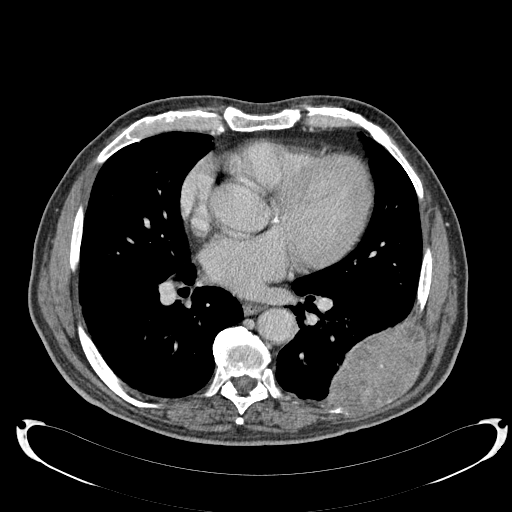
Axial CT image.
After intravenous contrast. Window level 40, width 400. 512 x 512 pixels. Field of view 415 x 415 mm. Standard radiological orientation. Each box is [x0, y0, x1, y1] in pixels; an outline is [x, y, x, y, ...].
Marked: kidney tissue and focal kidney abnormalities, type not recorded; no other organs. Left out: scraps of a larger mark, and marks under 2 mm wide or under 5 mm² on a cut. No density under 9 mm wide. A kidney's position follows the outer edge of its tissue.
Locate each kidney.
This slice is roughly 15 cm above the level of the kidneys and shows no kidney.
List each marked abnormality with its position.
None.